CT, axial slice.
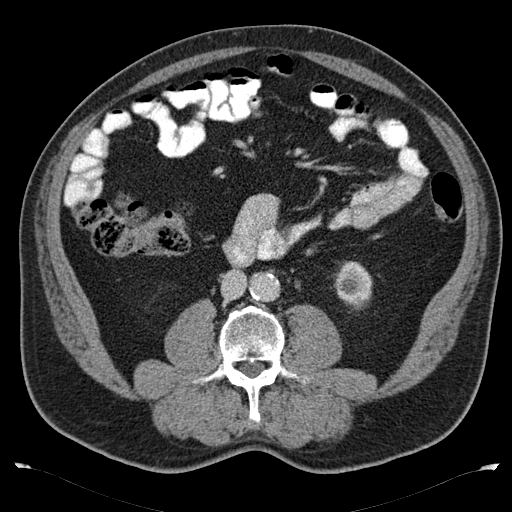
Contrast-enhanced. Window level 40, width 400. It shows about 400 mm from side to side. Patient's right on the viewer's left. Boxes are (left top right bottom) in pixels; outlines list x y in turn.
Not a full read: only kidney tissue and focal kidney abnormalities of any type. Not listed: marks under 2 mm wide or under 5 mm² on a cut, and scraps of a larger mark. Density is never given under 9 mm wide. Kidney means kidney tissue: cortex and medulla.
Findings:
Only the very edge of the right kidney is cut. Left kidney tissue: (333 260 374 310), cut through its lower pole.
Focal abnormality of the left kidney, 14 x 14 mm, at (339 277 359 297); mean about 15 HU, near water density.